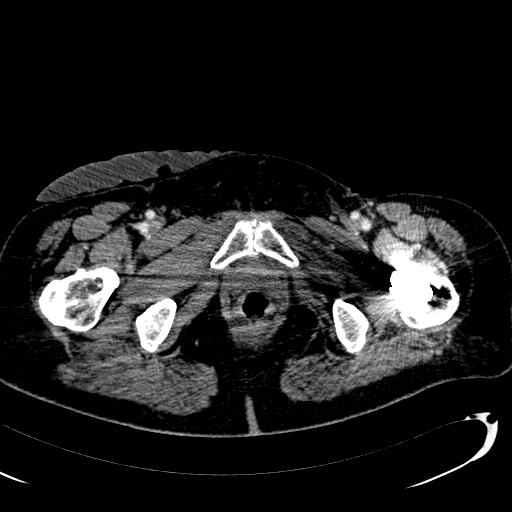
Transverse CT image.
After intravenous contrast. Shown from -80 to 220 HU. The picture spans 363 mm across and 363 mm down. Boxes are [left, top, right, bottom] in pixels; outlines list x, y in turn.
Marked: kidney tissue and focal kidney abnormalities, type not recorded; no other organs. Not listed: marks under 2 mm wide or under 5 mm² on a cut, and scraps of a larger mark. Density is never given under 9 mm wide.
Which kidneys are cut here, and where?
No kidney is on this slice, which lies roughly 16 cm below the level of the kidneys.
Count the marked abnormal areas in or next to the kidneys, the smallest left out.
None.